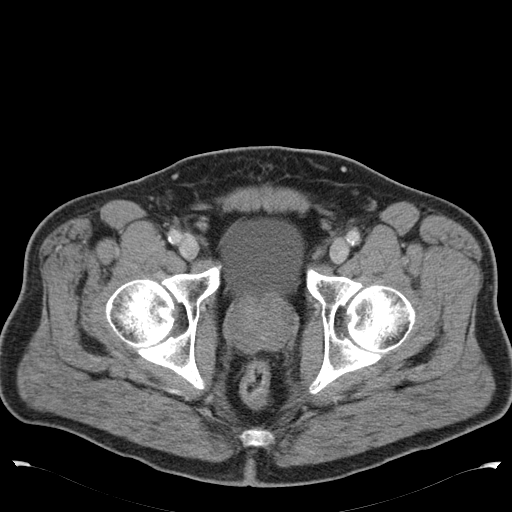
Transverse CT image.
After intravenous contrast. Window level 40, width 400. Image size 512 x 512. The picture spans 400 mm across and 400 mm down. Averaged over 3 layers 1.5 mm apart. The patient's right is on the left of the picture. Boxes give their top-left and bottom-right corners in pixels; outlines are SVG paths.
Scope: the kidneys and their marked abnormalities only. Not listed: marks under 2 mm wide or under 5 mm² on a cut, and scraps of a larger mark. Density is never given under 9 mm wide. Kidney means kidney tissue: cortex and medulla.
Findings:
The slice lies below the level of the kidneys, by roughly 18 cm; no kidney tissue is cut.